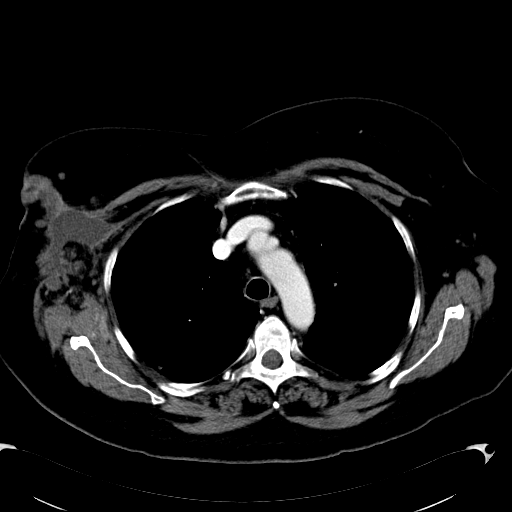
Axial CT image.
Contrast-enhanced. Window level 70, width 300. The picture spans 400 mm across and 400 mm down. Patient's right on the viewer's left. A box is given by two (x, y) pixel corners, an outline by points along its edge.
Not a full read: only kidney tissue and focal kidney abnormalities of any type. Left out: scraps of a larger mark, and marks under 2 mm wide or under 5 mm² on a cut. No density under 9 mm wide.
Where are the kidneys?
No kidney is on this slice, which lies roughly 18 cm above the level of the kidneys.
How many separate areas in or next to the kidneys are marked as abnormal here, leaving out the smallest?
None.